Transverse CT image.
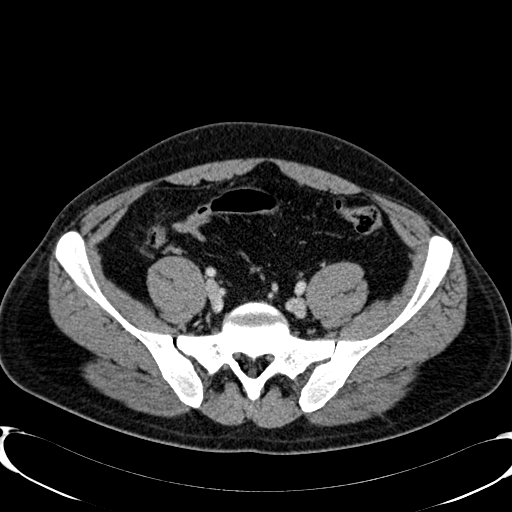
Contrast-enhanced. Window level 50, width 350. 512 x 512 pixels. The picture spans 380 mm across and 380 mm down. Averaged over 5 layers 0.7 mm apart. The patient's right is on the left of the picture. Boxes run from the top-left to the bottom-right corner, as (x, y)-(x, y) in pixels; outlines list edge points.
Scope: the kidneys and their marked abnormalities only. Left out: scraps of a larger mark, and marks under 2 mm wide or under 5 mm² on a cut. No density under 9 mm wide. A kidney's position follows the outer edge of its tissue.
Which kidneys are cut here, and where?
This slice is roughly 12 cm below the level of the kidneys and shows no kidney.
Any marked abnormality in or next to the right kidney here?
No.
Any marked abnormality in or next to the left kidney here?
No.